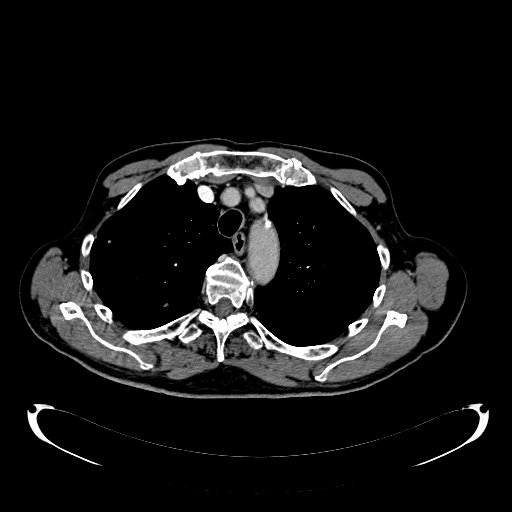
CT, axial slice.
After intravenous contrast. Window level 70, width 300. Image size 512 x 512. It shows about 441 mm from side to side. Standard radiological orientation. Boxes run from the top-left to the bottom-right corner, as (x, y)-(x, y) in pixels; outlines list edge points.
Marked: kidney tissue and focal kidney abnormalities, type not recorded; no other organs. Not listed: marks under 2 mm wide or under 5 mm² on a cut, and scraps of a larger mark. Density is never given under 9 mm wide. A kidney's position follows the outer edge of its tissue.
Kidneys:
This slice is roughly 20 cm above the level of the kidneys and shows no kidney.